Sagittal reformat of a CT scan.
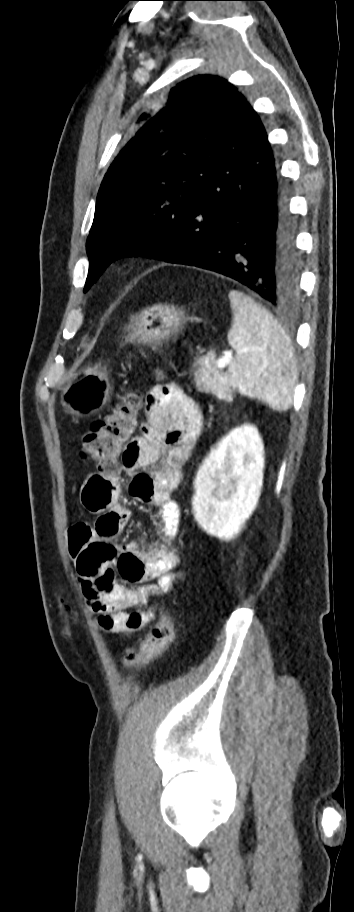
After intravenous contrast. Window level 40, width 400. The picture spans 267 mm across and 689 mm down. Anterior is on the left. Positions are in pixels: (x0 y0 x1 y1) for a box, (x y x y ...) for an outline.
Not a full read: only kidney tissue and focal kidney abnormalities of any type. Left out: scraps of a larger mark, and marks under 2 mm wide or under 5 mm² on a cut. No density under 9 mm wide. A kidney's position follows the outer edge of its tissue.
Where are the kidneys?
Left kidney (191 423 266 541).
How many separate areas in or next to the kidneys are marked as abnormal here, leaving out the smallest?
None to list on this cut.